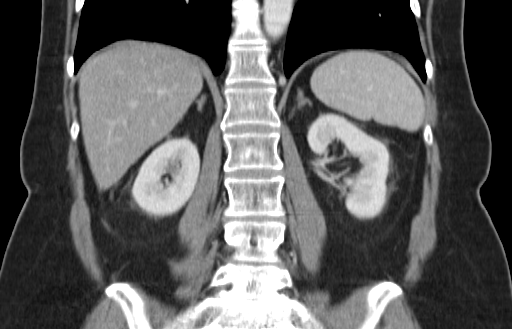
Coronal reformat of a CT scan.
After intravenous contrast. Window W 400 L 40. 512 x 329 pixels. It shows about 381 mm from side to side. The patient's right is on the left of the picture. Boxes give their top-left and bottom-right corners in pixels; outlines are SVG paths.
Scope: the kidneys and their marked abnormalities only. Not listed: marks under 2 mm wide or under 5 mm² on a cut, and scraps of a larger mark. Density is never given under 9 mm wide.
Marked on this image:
Right kidney x1=131 y1=134 x2=202 y2=218. Left kidney x1=305 y1=112 x2=390 y2=220.
No lesion is recorded in either kidney on this cut.